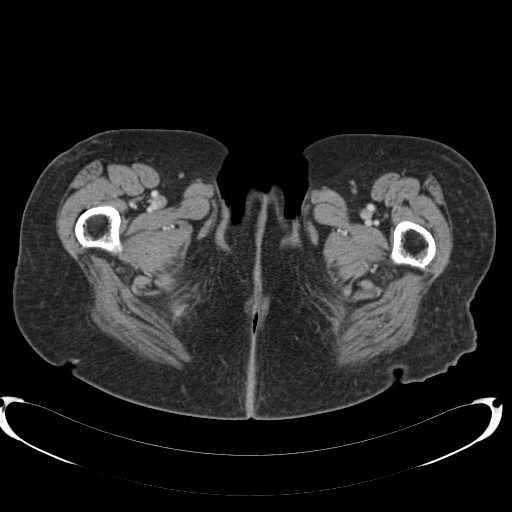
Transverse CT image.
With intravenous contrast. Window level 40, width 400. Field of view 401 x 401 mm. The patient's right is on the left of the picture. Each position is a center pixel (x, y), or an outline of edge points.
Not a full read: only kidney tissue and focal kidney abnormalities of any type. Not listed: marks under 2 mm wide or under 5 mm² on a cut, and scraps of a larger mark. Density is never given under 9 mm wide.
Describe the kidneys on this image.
No kidney is on this slice, which lies roughly 21 cm below the level of the kidneys.